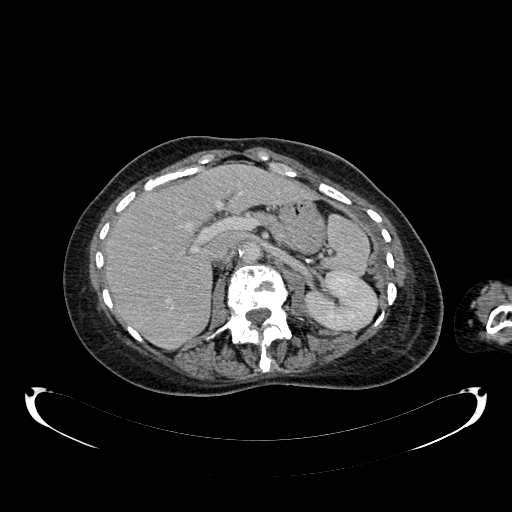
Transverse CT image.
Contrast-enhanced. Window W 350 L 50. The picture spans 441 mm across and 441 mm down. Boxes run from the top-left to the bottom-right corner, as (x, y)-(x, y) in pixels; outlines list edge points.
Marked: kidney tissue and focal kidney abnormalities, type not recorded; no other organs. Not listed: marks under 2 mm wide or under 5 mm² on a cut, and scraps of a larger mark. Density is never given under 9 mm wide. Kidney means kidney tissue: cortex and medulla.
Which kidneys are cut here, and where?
No right kidney on this image. Left kidney tissue: (303, 269)-(380, 333), at the level of its mid portion.
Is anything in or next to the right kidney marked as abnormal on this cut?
No.
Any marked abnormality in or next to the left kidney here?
No. The left kidney shows no marked focal abnormality here.